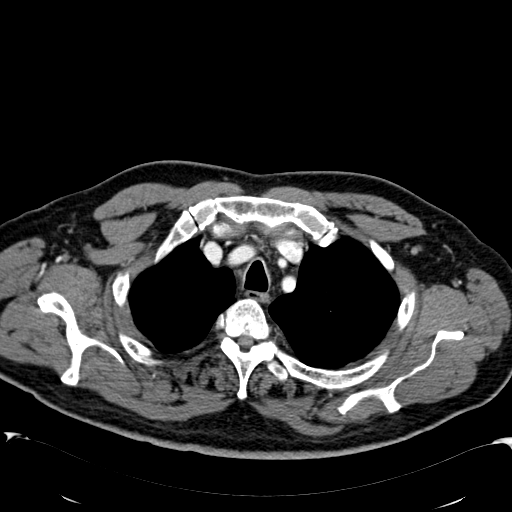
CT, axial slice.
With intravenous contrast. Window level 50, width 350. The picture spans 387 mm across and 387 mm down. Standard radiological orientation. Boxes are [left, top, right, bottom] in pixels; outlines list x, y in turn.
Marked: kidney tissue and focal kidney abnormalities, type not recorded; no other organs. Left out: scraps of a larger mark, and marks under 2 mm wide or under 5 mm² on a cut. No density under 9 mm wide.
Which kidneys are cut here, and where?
No kidney is on this slice, which lies roughly 22 cm above the level of the kidneys.
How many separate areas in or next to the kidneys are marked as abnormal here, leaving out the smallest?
None.